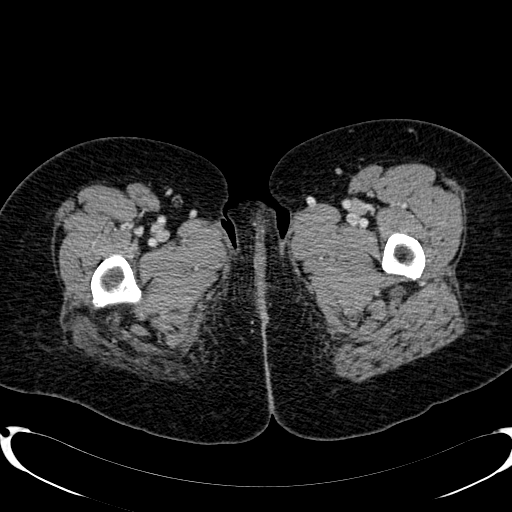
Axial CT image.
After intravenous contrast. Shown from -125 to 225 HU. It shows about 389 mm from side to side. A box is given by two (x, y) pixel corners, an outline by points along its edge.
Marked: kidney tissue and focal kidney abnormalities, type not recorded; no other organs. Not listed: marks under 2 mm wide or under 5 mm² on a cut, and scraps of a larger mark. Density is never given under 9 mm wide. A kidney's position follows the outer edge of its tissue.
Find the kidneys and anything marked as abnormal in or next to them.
The slice lies below the level of the kidneys, by about 25 cm; no kidney tissue is cut.